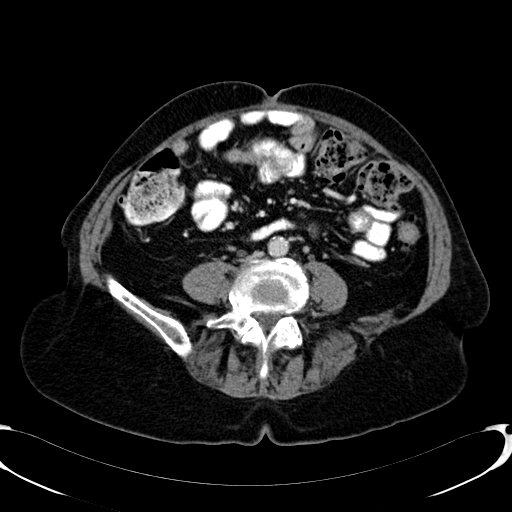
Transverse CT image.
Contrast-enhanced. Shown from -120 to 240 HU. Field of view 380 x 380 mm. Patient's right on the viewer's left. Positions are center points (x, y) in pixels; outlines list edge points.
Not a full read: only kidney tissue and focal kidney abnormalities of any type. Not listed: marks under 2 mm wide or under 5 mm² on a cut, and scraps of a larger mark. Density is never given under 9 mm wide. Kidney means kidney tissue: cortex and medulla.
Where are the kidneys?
This slice is less than 3 cm below the level of the kidneys and shows no kidney.
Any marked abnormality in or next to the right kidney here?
No.
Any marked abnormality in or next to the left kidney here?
No.